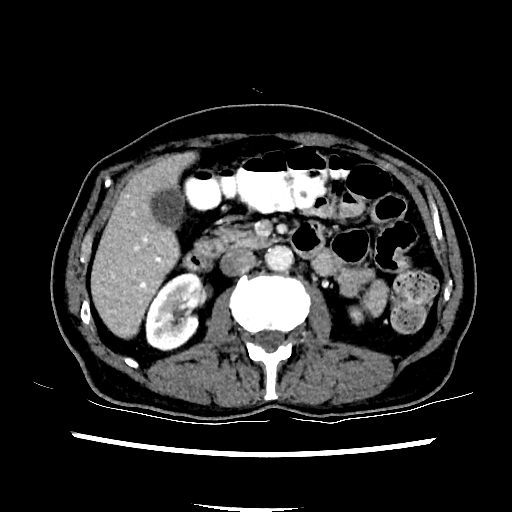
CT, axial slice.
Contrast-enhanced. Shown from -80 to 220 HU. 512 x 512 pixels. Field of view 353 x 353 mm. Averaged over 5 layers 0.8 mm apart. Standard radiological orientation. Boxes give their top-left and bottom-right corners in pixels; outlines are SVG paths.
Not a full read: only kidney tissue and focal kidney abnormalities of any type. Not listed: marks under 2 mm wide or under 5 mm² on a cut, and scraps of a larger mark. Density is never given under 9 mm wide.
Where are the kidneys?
Right kidney tissue: x1=144 y1=272 x2=202 y2=352. The left renal parenchyma is at x1=349 y1=307 x2=363 y2=323.
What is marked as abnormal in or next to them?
The left kidney shows no marked focal abnormality here.